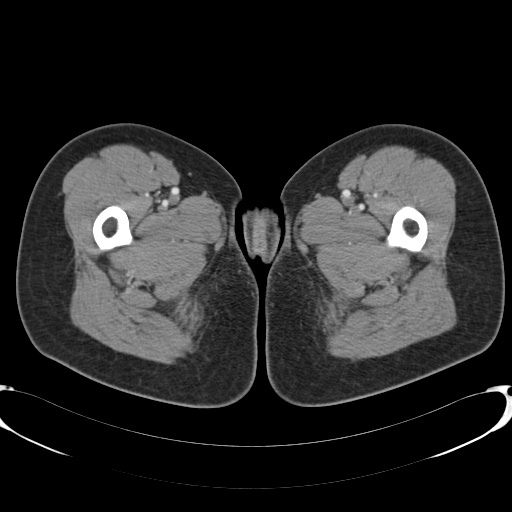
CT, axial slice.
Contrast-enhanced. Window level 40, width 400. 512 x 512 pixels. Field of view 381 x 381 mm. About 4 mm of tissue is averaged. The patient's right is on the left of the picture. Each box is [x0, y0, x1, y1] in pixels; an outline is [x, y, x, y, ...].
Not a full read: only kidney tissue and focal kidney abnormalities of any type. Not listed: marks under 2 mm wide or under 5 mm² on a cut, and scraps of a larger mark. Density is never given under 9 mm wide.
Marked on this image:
The slice lies below the level of the kidneys, by roughly 23 cm; no kidney tissue is cut.